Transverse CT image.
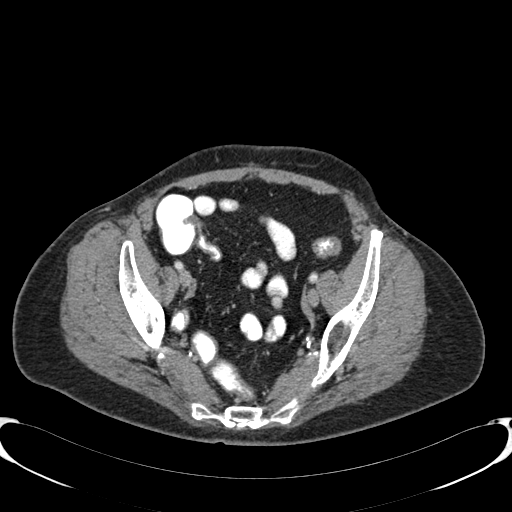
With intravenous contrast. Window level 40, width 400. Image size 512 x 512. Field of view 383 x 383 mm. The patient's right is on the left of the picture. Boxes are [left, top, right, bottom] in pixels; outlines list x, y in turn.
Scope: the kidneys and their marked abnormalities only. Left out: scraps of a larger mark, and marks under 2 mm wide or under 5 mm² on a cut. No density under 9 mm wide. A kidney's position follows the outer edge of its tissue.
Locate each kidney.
This slice is about 10 cm below the level of the kidneys and shows no kidney.
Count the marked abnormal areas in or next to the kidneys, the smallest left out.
None.